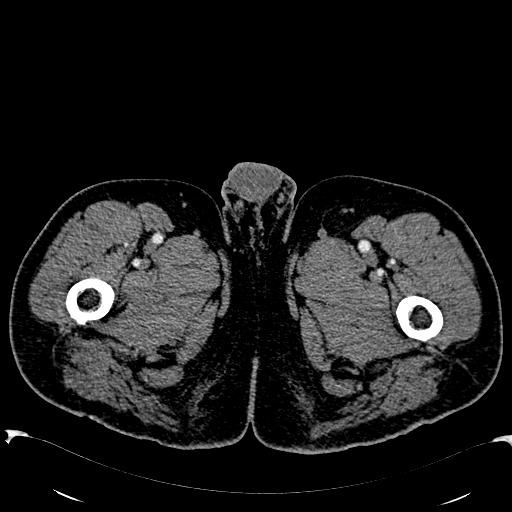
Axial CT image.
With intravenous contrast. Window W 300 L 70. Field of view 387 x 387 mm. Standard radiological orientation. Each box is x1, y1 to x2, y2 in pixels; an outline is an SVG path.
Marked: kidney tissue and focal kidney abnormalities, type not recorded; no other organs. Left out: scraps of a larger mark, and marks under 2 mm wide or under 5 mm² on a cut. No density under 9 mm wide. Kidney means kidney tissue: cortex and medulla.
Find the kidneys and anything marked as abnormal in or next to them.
This slice is roughly 27 cm below the level of the kidneys and shows no kidney.